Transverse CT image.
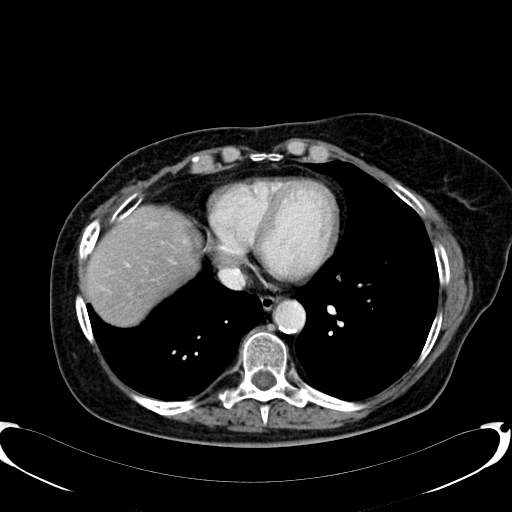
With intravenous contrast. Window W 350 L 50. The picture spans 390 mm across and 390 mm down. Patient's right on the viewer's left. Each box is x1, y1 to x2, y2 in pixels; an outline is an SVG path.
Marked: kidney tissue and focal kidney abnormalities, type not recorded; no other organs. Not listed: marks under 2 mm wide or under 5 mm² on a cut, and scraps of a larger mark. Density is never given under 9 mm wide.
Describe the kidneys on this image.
No kidney is on this slice, which lies about 9 cm above the level of the kidney.